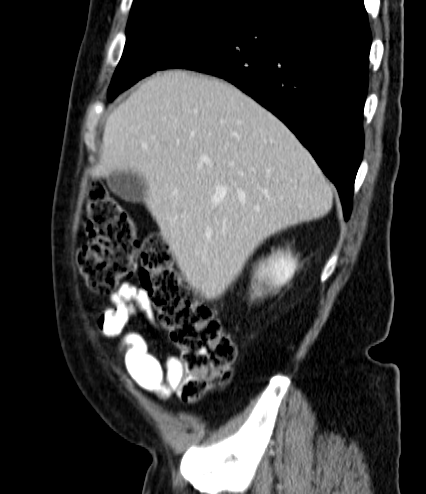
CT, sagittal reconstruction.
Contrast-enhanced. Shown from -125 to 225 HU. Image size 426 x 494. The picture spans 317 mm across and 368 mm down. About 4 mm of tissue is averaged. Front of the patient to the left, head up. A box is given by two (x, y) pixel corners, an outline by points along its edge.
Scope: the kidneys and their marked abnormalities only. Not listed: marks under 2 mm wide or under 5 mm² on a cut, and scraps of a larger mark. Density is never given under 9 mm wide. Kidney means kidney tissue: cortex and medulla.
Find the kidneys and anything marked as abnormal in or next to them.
The right renal parenchyma is at (250, 250)-(299, 298).
No focal abnormality is marked in the right kidney on this image.